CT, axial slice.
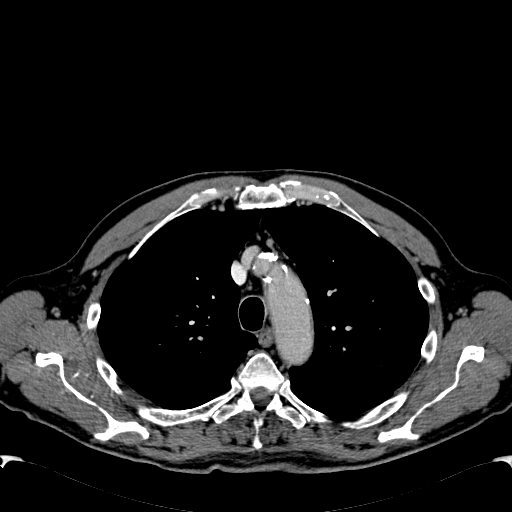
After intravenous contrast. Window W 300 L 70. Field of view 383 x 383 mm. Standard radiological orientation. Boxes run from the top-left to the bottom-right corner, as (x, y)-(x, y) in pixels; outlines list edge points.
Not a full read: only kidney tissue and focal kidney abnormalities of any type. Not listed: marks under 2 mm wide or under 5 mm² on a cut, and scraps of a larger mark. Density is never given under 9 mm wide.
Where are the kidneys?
The slice lies above the level of the kidneys, by roughly 19 cm; no kidney tissue is cut.
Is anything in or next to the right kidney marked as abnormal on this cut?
No.
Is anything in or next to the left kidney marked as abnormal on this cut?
No.